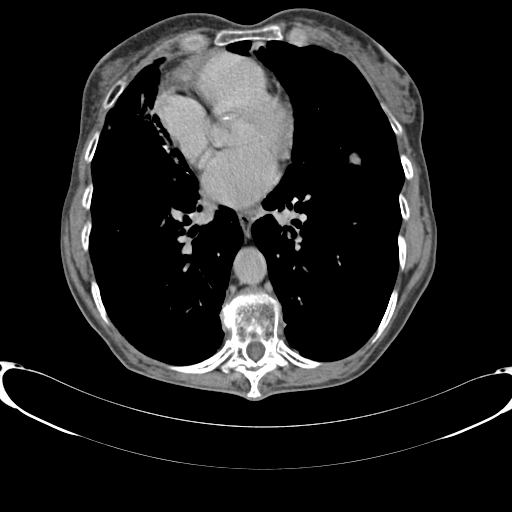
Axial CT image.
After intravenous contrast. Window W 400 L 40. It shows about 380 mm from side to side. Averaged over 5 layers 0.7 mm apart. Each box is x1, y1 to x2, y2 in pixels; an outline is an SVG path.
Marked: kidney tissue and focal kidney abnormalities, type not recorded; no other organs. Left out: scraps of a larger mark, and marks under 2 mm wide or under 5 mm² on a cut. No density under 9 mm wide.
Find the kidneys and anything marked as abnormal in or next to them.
This slice is roughly 6 cm above the level of the kidneys and shows no kidney.